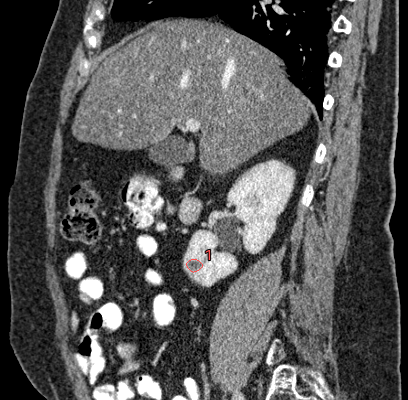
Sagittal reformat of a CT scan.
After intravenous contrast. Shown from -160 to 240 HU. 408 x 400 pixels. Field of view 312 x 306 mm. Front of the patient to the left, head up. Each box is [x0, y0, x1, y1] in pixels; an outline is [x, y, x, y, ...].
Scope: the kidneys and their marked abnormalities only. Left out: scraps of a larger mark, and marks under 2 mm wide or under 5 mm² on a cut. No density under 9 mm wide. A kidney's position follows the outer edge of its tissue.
Right kidney tissue: in two parts, outline [198, 230, 205, 230, 216, 236, 217, 247, 213, 248, 211, 251, 212, 252, 230, 254, 236, 262, 236, 267, 232, 272, 218, 279, 212, 286, 202, 286, 194, 282, 184, 269, 184, 259, 188, 250, 190, 240, 192, 235] and outline [272, 159, 277, 159, 292, 170, 295, 174, 294, 184, 290, 196, 276, 220, 276, 224, 272, 234, 261, 251, 253, 253, 250, 252, 244, 245, 244, 223, 238, 216, 235, 208, 232, 206, 229, 200, 229, 192, 244, 174, 260, 163, 267, 162].
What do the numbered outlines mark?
1. The right kidney has a focal lesion of 10 x 8 mm, anterior lower pole.